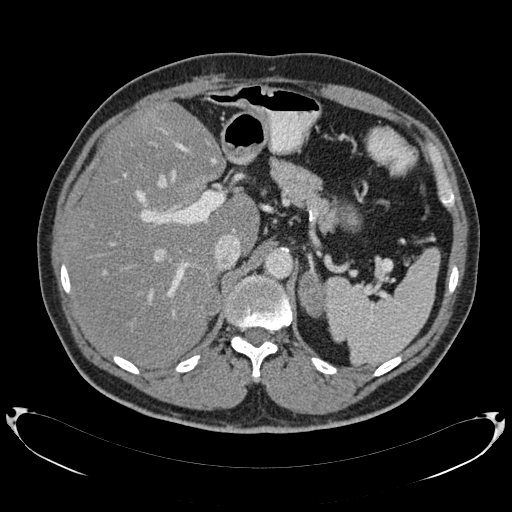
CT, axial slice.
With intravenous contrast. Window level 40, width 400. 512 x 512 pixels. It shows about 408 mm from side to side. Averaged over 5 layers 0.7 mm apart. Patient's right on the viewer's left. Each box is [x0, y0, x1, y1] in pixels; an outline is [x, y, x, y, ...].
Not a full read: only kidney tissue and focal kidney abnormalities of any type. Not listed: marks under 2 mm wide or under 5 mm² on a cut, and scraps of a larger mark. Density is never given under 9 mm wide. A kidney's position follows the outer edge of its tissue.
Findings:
No kidney is on this slice, which lies less than 3 cm above the level of the kidneys.